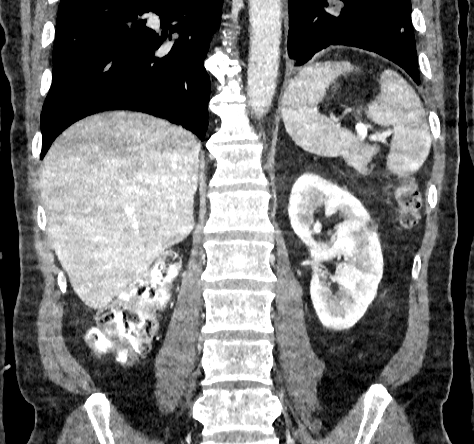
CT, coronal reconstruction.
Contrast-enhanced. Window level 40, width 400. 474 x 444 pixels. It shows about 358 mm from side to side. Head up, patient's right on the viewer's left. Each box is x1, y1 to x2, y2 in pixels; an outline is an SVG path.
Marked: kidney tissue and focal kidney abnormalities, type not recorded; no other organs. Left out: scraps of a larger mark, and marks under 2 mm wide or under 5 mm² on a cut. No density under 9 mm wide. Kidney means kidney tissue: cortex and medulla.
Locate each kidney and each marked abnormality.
There is no right kidney. Left kidney tissue: outline M307 174L319 175L324 180L344 189L352 194L354 197H356L370 215V219L364 225L366 230L368 232L377 233L379 235V243L382 249L383 256L382 277L377 285L374 298L372 302L369 304L365 313L356 323L346 330L328 329L321 323L319 317L316 314V310L313 307L311 299L312 269L309 264L308 250L297 236L290 221L288 205L290 203L292 188L300 177Z.
12 by 11 mm abnormality of the left kidney, lateral part, at x1=363 y1=218 x2=379 y2=234; attenuation near 45 HU, lower than the kidney tissue beside it (about 185 HU).